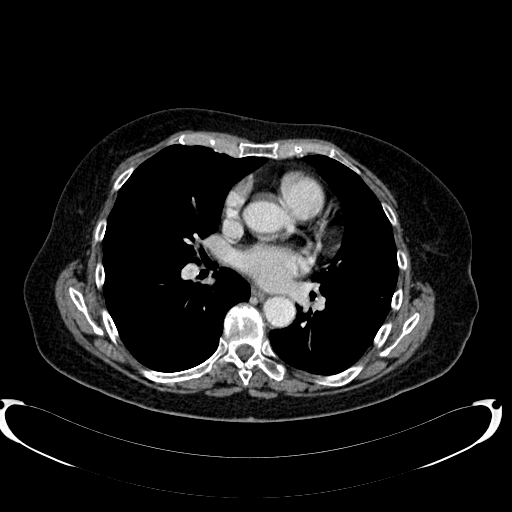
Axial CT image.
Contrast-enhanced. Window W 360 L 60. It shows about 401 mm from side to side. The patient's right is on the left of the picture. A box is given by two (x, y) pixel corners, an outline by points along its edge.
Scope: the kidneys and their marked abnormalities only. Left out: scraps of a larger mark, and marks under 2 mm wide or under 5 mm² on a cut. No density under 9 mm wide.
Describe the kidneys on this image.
This slice is about 11 cm above the level of the kidneys and shows no kidney.